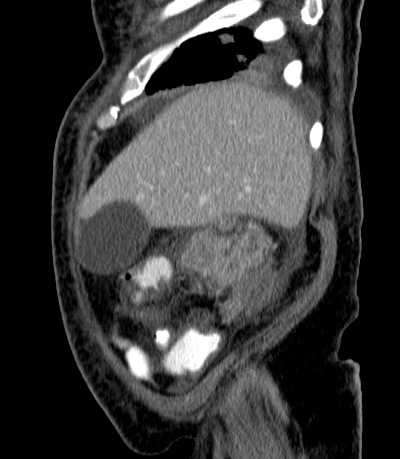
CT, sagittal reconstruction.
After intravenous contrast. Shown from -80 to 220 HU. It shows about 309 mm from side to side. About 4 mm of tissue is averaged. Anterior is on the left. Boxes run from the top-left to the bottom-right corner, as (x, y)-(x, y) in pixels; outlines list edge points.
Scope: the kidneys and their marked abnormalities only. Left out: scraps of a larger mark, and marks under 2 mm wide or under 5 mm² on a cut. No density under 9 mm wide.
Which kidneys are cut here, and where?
On the right, this cut meets only the focal abnormality; it joins the kidney tissue on other slices.
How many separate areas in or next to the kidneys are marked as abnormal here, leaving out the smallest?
One.
- 84 x 80 mm focal abnormality of the right kidney, outline (222, 219) (233, 220) (236, 223) (233, 224) (239, 226) (243, 226) (250, 222) (258, 222) (265, 228) (266, 233) (272, 236) (271, 252) (276, 256) (277, 260) (273, 266) (273, 269) (276, 272) (276, 275) (271, 278) (272, 281) (268, 283) (273, 287) (269, 289) (274, 292) (267, 300) (267, 309) (265, 311) (252, 312) (250, 315) (252, 318) (251, 319) (234, 321) (224, 319) (222, 317) (206, 318) (218, 308) (219, 307) (216, 305) (216, 302) (223, 301) (227, 298) (225, 297) (214, 295) (211, 292) (197, 291) (199, 289) (195, 284) (198, 282) (198, 280) (204, 277) (200, 274) (189, 272) (185, 266) (180, 262) (180, 257) (182, 255) (180, 251) (190, 242) (188, 236) (206, 233) (208, 231) (206, 228) (212, 226) (215, 223) (218, 223); attenuation near 50 HU.